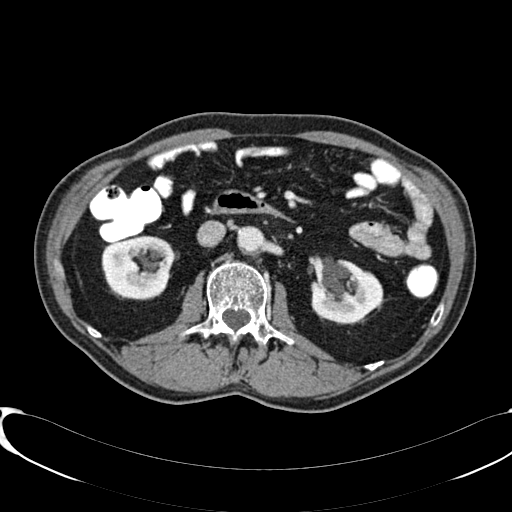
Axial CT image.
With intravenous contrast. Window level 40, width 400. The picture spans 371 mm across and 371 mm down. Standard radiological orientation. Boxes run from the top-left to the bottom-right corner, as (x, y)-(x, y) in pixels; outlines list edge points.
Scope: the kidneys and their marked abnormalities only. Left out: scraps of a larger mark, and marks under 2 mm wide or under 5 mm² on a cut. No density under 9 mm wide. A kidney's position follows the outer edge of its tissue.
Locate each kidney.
Right kidney (102, 235)-(176, 301). Left kidney (309, 259)-(384, 325).
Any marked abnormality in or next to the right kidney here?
No. No abnormality is recorded in the right kidney on this cut.
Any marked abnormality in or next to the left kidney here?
No. No abnormality is recorded in the left kidney on this cut.